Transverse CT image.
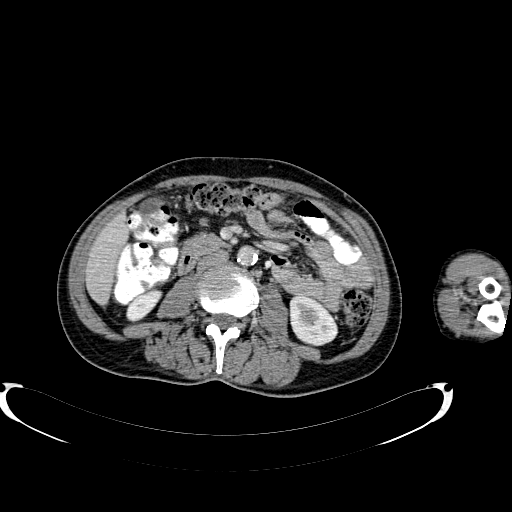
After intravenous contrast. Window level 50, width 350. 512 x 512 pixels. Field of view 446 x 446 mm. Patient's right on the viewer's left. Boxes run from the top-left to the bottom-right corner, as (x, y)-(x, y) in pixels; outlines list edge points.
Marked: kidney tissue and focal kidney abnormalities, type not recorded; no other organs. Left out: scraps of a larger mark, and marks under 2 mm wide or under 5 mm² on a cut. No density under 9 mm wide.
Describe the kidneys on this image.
Right kidney tissue: (125, 287)-(165, 323); the slice crosses its lower pole. The left renal parenchyma is at (288, 294)-(339, 348), at the level of its lower pole.
No focal abnormality is recorded in either kidney on this cut.